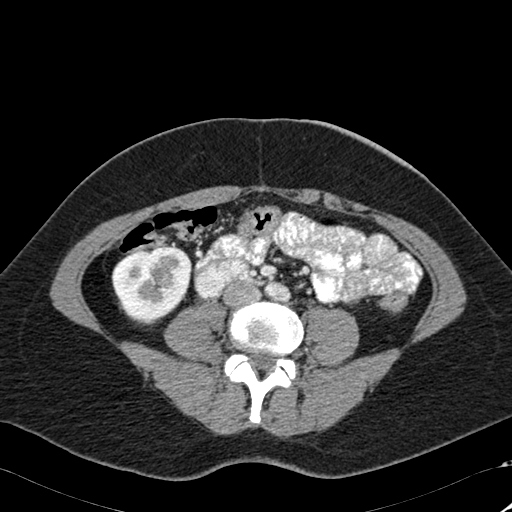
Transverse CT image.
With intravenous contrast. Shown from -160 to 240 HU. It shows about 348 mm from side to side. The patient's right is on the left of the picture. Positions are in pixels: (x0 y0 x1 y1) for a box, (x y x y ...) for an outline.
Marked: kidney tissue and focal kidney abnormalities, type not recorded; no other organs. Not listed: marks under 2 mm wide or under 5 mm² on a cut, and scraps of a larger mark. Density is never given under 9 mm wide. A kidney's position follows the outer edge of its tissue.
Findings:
Right kidney tissue: outline (158 248 177 248 186 254 189 258 191 267 190 279 182 299 171 312 154 322 141 322 130 316 121 305 121 301 114 286 114 272 119 263 123 259 141 251 153 250); the slice crosses its lower pole. No left kidney on this image.
No abnormality is recorded in the right kidney on this cut.